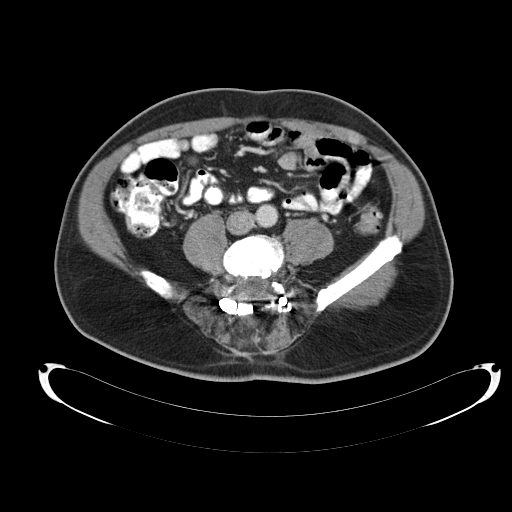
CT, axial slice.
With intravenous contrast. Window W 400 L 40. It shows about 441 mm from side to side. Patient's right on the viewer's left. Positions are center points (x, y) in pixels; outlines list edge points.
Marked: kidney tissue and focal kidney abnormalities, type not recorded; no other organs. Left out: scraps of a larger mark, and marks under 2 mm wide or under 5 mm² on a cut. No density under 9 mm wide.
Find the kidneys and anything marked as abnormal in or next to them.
The slice lies below the level of the kidneys, by about 3 cm; no kidney tissue is cut.